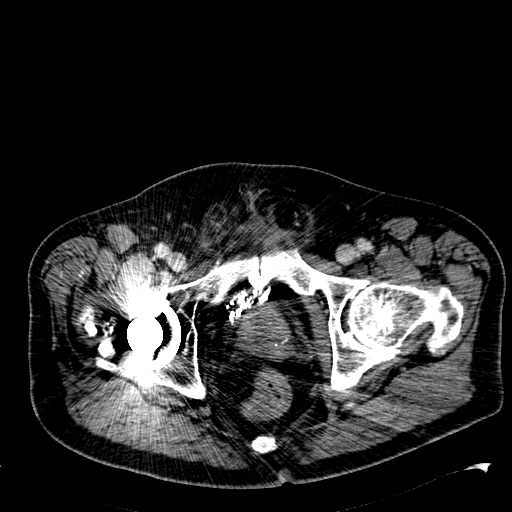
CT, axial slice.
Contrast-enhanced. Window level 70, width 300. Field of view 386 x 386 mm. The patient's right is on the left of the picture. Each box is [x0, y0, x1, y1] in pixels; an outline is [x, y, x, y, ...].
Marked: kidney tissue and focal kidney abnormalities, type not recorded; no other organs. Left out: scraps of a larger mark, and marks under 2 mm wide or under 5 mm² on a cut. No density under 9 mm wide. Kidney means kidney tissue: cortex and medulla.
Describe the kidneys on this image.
The slice lies below the level of the kidney, by roughly 15 cm; no kidney tissue is cut.